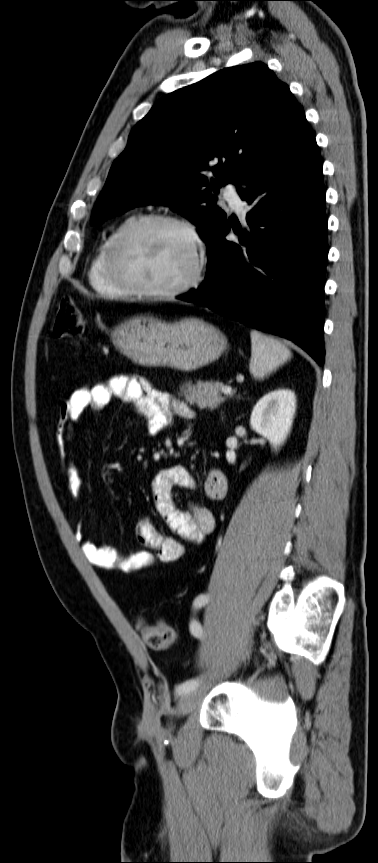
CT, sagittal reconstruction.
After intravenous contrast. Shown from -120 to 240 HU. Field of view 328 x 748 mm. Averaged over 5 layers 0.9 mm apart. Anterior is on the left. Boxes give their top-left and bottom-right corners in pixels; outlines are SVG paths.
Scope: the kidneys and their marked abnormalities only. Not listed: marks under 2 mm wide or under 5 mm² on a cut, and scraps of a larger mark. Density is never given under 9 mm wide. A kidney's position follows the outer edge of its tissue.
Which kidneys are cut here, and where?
The left renal parenchyma is at x1=247 y1=386 x2=299 y2=450.
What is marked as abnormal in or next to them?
No focal lesion is recorded in the left kidney on this cut.